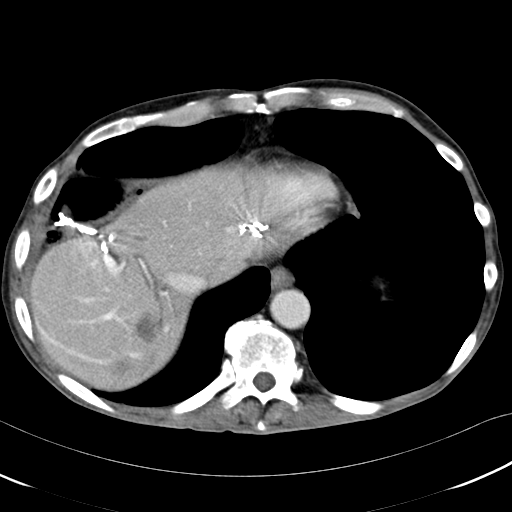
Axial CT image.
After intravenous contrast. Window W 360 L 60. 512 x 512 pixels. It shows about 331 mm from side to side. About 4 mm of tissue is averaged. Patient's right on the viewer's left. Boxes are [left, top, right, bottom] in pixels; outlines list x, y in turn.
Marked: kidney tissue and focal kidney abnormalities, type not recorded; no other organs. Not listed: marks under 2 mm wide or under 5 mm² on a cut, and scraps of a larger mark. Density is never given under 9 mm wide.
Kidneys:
The slice lies above the level of the kidneys, by less than 3 cm; no kidney tissue is cut.